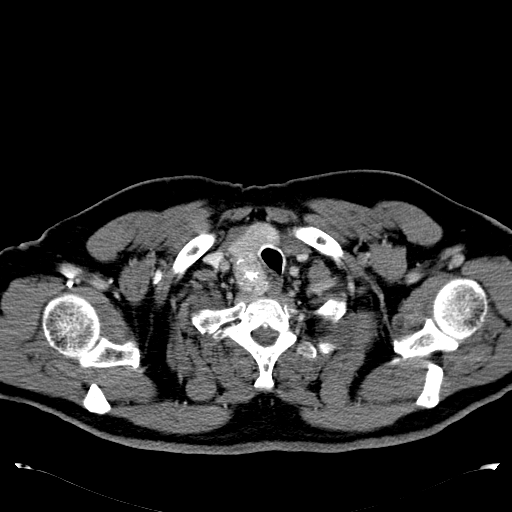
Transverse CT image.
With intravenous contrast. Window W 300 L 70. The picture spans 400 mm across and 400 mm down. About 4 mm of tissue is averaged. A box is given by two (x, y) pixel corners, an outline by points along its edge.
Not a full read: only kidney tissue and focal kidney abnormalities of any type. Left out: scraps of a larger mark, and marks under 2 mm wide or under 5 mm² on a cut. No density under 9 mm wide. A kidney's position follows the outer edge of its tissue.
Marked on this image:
The slice lies above the level of the kidneys, by about 27 cm; no kidney tissue is cut.